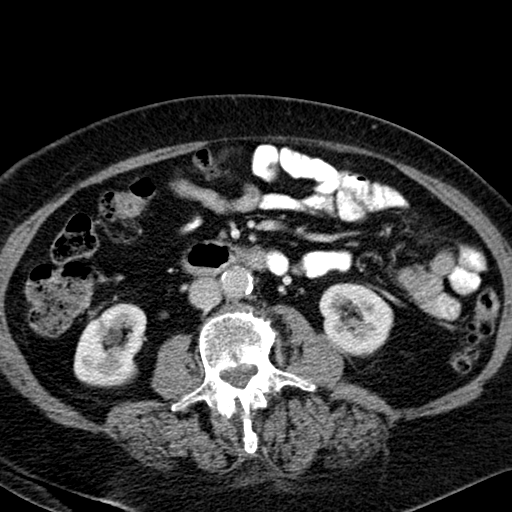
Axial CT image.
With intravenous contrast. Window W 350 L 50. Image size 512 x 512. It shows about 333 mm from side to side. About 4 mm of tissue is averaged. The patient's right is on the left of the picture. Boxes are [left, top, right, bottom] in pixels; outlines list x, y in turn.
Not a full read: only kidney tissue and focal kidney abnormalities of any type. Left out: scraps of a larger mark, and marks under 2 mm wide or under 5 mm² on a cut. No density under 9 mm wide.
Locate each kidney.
Right kidney tissue: outline [118, 304, 131, 304, 136, 308, 140, 309, 147, 318, 145, 334, 143, 335, 143, 341, 141, 342, 140, 349, 135, 353, 134, 357, 132, 358, 132, 362, 135, 366, 134, 377, 131, 380, 127, 381, 126, 383, 116, 384, 115, 386, 98, 386, 97, 384, 85, 383, 84, 381, 78, 378, 74, 371, 75, 354, 77, 353, 77, 347, 78, 343, 80, 342, 81, 335, 83, 334, 86, 327, 89, 325, 91, 321, 96, 320, 106, 311, 108, 311, 109, 309, 113, 308]. Left kidney tissue: outline [334, 284, 361, 284, 365, 288, 371, 289, 391, 308, 391, 331, 387, 335, 386, 341, 378, 348, 377, 351, 372, 352, 371, 354, 364, 355, 347, 354, 346, 352, 341, 351, 340, 348, 330, 338, 327, 337, 326, 333, 324, 332, 324, 318, 319, 310, 319, 303, 324, 292]; the slice crosses its lower pole.
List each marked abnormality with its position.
No focal abnormality is recorded in either kidney on this cut.